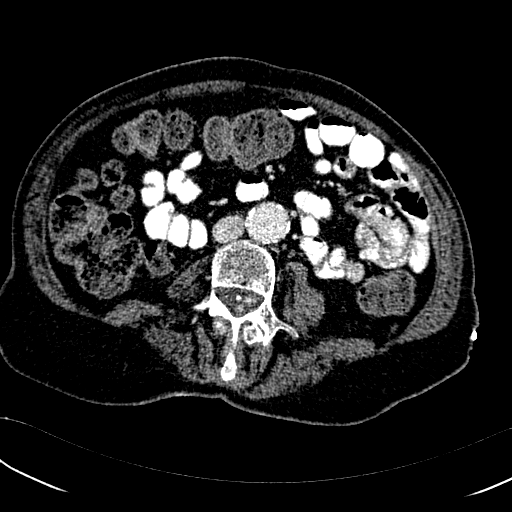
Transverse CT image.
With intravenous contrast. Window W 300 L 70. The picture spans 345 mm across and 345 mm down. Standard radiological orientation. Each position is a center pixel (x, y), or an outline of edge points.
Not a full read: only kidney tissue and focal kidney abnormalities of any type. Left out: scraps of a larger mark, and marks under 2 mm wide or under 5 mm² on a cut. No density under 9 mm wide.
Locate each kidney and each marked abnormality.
The slice lies below the level of the kidney, by less than 3 cm; no kidney tissue is cut.